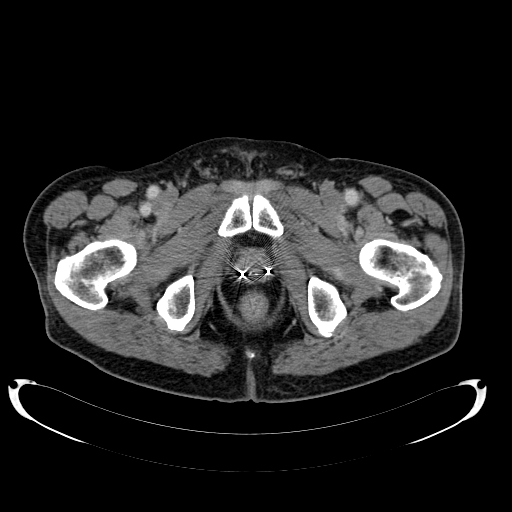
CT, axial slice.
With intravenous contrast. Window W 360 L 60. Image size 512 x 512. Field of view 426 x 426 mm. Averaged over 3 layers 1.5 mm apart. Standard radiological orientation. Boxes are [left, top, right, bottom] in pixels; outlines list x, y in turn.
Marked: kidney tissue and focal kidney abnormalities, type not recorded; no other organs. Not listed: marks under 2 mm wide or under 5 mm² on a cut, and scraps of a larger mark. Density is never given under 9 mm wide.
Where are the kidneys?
This slice is about 19 cm below the level of the kidneys and shows no kidney.
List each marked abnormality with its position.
None.